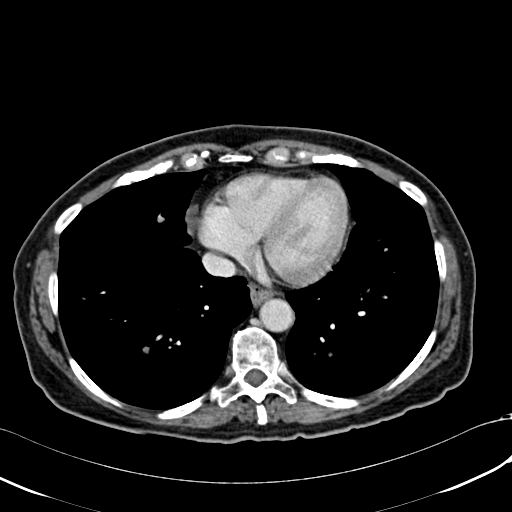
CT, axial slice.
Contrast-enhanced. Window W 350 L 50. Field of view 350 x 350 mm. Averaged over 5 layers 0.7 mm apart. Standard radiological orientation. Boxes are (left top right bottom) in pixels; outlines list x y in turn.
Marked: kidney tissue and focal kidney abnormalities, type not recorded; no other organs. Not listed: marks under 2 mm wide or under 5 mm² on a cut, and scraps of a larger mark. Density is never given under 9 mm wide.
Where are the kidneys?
The slice lies above the level of the kidneys, by about 8 cm; no kidney tissue is cut.
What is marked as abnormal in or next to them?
None.